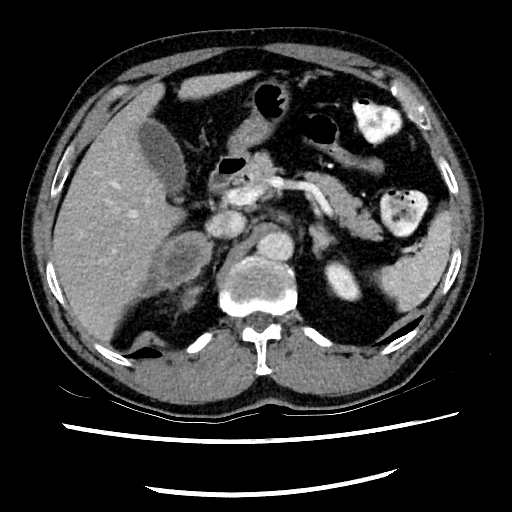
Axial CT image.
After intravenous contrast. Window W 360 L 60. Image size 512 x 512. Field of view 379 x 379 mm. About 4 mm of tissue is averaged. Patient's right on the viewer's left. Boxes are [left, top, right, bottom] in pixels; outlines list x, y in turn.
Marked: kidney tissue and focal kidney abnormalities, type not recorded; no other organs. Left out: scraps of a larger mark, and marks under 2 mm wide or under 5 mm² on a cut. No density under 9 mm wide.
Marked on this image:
Right kidney [183, 286, 199, 308]. Left kidney tissue: [324, 260, 363, 302], cut through its upper pole.
- Mass next to the right kidney, 64 x 35 mm, outline [188, 232, 201, 233, 211, 243, 210, 260, 202, 267, 198, 276, 186, 280, 172, 289, 164, 290, 160, 293, 151, 296, 142, 296, 139, 290, 142, 283, 143, 276, 157, 248, 162, 243]; probably arising from the adrenal gland; attenuation near 45 HU.
No abnormality is recorded in the left kidney on this cut.